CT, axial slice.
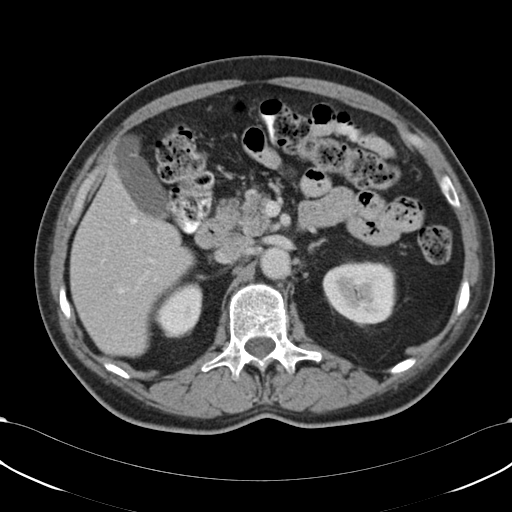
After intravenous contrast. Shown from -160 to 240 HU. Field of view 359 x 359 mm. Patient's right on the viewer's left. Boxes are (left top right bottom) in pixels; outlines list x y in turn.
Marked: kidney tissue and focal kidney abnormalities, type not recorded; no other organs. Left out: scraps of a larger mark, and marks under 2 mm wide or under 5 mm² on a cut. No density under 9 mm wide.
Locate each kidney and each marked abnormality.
Right kidney tissue: outline (188 285 195 285 196 287 200 288 200 317 198 318 194 327 189 329 188 331 182 332 181 334 177 335 167 334 167 332 161 327 161 323 158 321 158 309 171 294 173 294 177 290 180 290 181 288 187 287); the slice crosses its upper pole. Left kidney tissue: outline (365 262 371 262 372 264 385 265 394 274 395 297 391 314 384 321 378 322 377 324 358 324 357 322 352 321 351 319 339 314 337 310 332 307 324 290 324 278 329 271 333 270 334 268 340 267 341 265 364 264), cut through its upper pole.
No focal abnormality is marked in either kidney on this image.